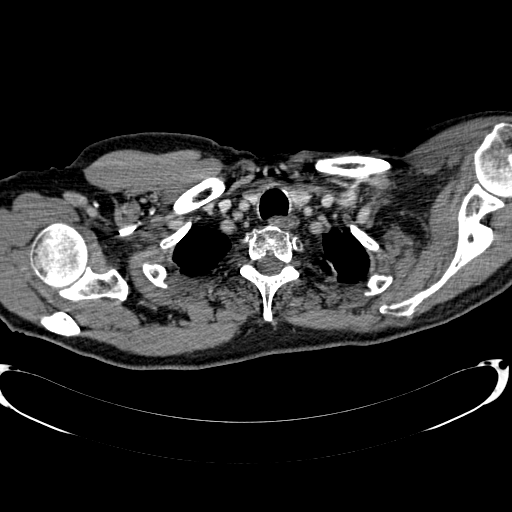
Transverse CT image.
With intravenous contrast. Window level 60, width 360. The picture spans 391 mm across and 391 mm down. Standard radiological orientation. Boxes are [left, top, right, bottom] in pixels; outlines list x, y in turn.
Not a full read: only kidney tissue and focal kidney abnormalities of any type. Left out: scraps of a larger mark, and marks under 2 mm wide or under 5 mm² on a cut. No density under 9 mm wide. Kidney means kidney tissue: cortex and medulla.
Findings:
The slice lies above the level of the kidneys, by about 28 cm; no kidney tissue is cut.